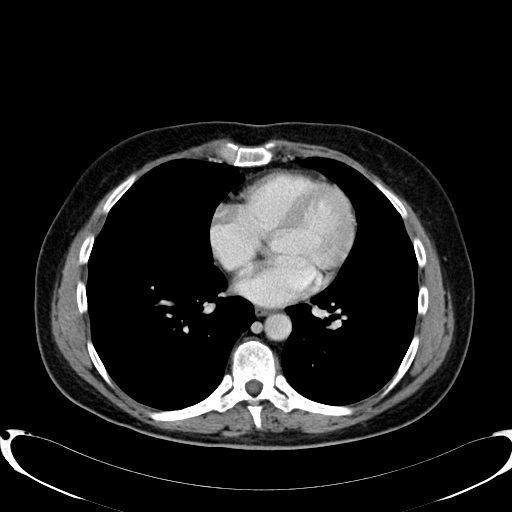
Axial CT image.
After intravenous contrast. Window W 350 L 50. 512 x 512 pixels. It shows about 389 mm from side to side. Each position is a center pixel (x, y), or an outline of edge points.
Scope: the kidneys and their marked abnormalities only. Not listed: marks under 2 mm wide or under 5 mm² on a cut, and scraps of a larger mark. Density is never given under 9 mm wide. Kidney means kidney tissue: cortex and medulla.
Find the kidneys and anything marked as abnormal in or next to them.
No kidney is on this slice, which lies roughly 9 cm above the level of the kidneys.